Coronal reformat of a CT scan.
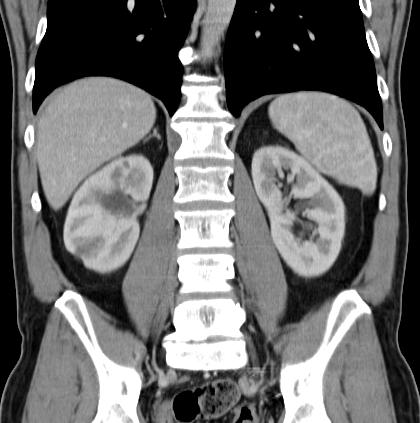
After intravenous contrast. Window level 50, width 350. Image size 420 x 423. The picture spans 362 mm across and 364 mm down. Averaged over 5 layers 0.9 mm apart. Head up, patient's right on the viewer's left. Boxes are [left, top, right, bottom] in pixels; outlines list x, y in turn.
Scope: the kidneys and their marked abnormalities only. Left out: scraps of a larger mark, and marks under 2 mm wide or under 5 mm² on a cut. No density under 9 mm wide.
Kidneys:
Right kidney tissue: outline [133, 155, 142, 155, 151, 163, 153, 169, 153, 182, 150, 196, 144, 203, 136, 203, 135, 208, 131, 198, 126, 192, 124, 190, 117, 189, 104, 200, 104, 205, 108, 209, 114, 209, 116, 211, 120, 211, 126, 214, 131, 214, 134, 211, 137, 211, 137, 220, 139, 225, 135, 246, 128, 260, 122, 267, 108, 274, 97, 273, 94, 270, 86, 267, 83, 263, 80, 263, 76, 258, 81, 258, 85, 255, 86, 250, 83, 247, 78, 250, 78, 256, 74, 256, 66, 249, 64, 244, 63, 230, 65, 226, 67, 212, 74, 194, 89, 176, 91, 176, 95, 172, 107, 165, 109, 162, 115, 159, 125, 158]. Left kidney [250, 143, 347, 279].
Focal abnormality of the right kidney, at [77, 246, 87, 259]; seen only at its margin on this cut. Focal abnormality of the right kidney, at [121, 160, 131, 168]; seen only at its margin on this cut.